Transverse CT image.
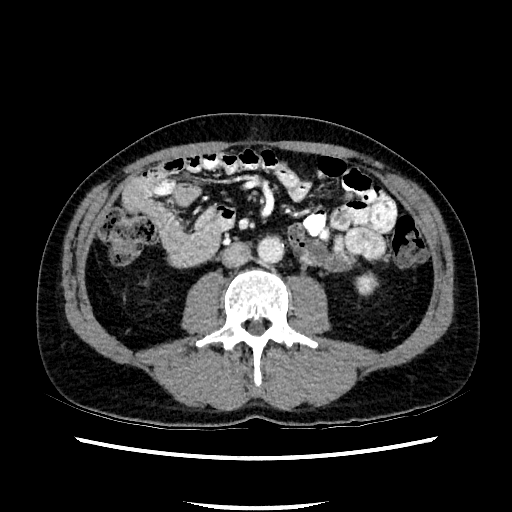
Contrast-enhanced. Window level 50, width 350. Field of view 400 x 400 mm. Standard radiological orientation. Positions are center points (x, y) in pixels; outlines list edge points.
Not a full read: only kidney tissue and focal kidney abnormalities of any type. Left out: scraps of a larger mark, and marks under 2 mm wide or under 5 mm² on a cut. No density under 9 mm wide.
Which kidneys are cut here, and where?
This cut lies at the very end of the right kidney. Left kidney tissue: outline (367, 274) (371, 274) (374, 276) (376, 280) (376, 285) (370, 293) (362, 294) (358, 291) (356, 284) (357, 278) (359, 278) (362, 275), cut through its lower pole.
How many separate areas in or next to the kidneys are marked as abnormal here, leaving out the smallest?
None.
The left kidney shows no marked focal abnormality here.